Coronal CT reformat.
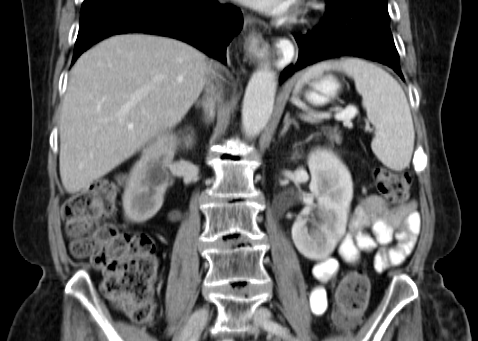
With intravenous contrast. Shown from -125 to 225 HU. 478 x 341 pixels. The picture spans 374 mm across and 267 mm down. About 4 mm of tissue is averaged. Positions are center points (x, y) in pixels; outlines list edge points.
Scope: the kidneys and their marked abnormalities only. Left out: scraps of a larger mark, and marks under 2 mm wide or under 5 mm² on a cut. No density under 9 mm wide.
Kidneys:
Right kidney tissue: outline (169, 130) (178, 135) (173, 151) (173, 159) (170, 162) (170, 164) (162, 171) (162, 175) (165, 178) (166, 182) (166, 189) (161, 209) (152, 218) (144, 222) (130, 222) (125, 216) (123, 205) (125, 188) (127, 185) (129, 173) (149, 144) (159, 134). Left kidney tissue: outline (314, 149) (327, 149) (335, 153) (349, 170) (353, 184) (353, 197) (350, 204) (350, 210) (346, 223) (345, 232) (334, 250) (330, 254) (323, 257) (321, 260) (309, 260) (304, 257) (296, 248) (291, 236) (292, 226) (296, 219) (299, 216) (302, 216) (309, 212) (317, 203) (317, 199) (310, 191) (310, 181) (312, 176) (308, 165) (308, 156).
No abnormality is recorded in either kidney on this cut.